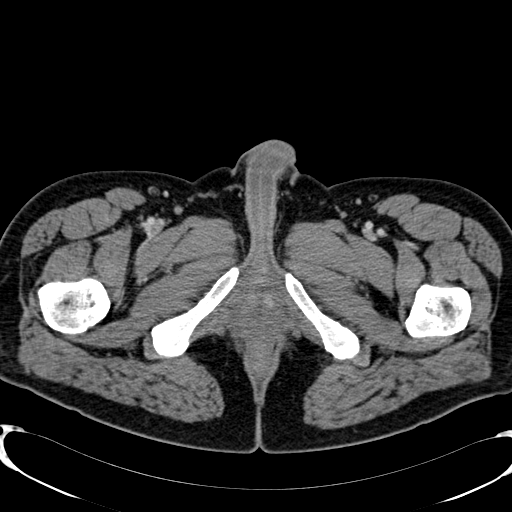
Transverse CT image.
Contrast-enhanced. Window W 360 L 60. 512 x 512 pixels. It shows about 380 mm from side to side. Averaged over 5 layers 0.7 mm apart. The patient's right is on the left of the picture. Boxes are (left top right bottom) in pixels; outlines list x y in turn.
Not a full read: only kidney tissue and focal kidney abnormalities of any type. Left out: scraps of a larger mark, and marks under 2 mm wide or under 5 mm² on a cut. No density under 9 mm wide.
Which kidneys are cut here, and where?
The slice lies below the level of the kidneys, by about 27 cm; no kidney tissue is cut.
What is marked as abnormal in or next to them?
None.